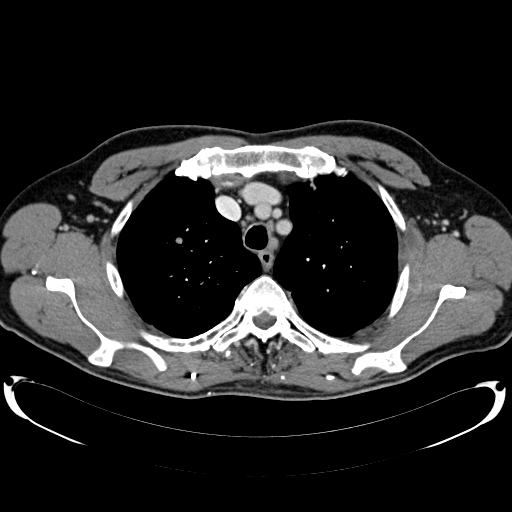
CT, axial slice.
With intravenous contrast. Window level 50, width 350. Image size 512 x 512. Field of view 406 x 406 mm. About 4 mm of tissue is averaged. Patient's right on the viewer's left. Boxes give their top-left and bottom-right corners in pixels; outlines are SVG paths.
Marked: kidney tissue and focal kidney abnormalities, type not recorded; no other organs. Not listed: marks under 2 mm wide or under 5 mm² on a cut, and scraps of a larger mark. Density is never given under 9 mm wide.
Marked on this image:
This slice is roughly 24 cm above the level of the kidneys and shows no kidney.